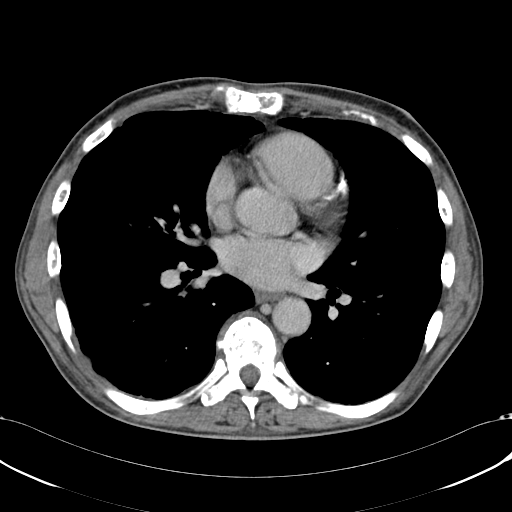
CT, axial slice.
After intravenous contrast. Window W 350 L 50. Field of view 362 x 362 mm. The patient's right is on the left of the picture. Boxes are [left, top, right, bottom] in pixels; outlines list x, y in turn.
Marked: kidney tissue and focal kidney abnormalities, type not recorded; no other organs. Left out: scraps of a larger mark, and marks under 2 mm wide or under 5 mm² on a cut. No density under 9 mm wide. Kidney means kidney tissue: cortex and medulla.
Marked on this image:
This slice is roughly 11 cm above the level of the kidneys and shows no kidney.